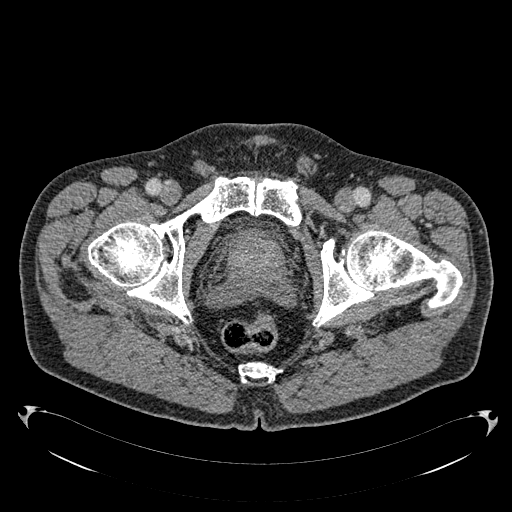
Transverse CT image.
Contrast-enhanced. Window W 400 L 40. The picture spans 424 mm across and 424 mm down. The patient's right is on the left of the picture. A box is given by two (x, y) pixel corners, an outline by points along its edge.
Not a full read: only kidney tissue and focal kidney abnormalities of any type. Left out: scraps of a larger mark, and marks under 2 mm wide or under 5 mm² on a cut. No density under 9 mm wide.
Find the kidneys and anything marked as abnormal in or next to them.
This slice is about 19 cm below the level of the kidney and shows no kidney.